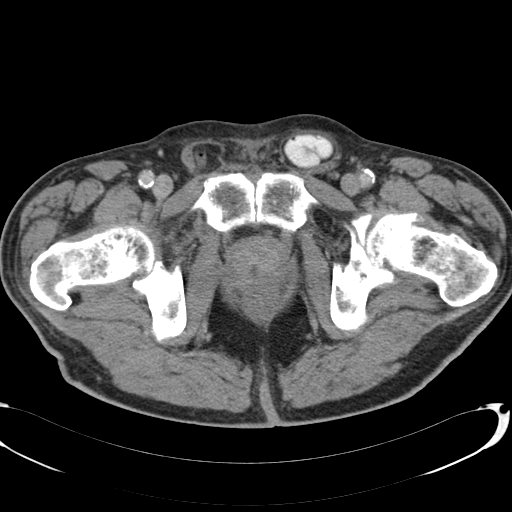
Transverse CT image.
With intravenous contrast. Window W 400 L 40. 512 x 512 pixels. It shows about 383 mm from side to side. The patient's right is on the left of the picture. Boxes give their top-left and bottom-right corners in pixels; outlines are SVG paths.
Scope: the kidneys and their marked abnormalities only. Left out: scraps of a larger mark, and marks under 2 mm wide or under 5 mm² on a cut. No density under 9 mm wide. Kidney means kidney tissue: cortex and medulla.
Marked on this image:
This slice is about 13 cm below the level of the kidneys and shows no kidney.